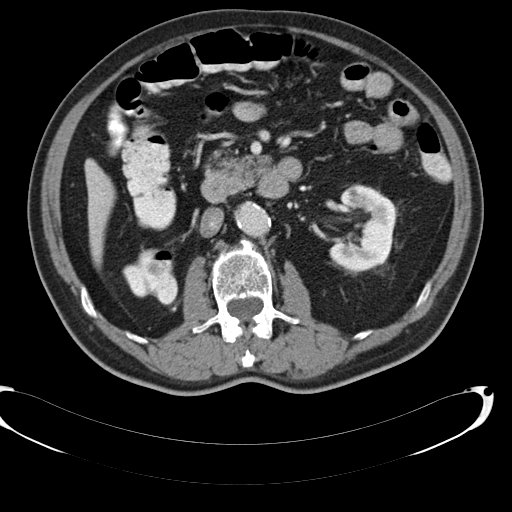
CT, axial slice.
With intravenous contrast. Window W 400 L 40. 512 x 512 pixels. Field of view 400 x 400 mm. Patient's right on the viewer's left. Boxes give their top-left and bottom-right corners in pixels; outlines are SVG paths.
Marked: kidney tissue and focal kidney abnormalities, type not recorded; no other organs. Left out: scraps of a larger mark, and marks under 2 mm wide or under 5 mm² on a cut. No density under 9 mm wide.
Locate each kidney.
The right kidney is absent. The left renal parenchyma is at x1=328 y1=182 x2=398 y2=273, cut through its middle third.
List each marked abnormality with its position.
- Left renal focal abnormality, at x1=349 y1=187 x2=357 y2=194; smaller than 5 mm in this plane.